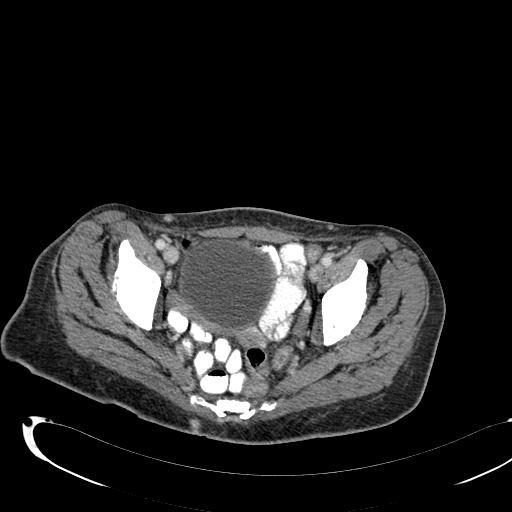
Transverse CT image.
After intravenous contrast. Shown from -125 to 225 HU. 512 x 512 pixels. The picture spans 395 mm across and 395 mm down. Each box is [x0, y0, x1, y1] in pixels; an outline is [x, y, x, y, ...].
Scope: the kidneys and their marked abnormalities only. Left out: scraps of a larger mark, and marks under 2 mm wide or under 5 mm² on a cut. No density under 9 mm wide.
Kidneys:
No kidney is on this slice, which lies roughly 10 cm below the level of the kidneys.